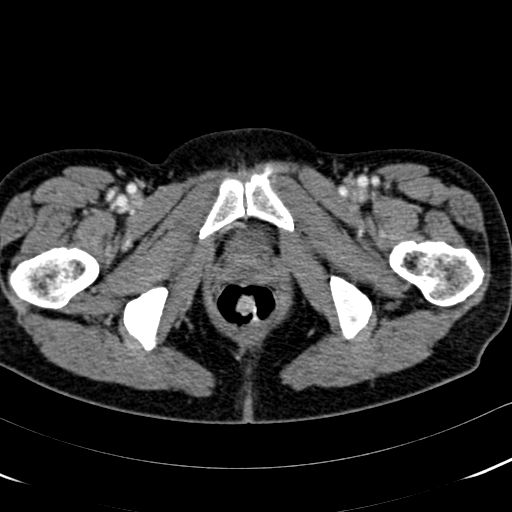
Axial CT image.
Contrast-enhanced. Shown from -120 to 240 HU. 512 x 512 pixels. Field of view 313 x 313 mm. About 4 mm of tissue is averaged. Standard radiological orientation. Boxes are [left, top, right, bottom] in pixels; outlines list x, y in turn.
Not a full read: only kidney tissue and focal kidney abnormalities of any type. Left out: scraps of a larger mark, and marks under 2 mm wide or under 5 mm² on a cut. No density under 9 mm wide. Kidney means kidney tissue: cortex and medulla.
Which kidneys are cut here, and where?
The slice lies below the level of the kidneys, by about 20 cm; no kidney tissue is cut.
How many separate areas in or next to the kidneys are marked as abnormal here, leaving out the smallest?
None.